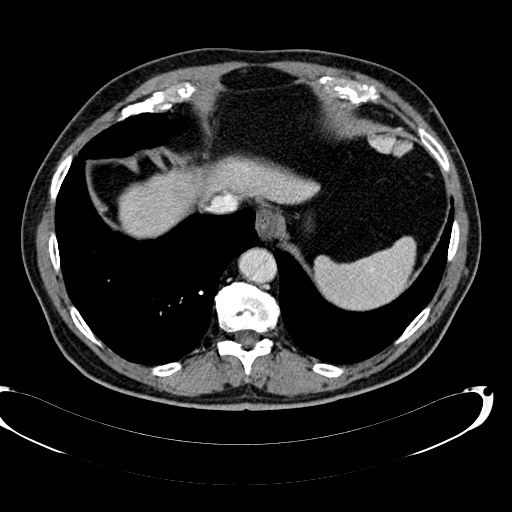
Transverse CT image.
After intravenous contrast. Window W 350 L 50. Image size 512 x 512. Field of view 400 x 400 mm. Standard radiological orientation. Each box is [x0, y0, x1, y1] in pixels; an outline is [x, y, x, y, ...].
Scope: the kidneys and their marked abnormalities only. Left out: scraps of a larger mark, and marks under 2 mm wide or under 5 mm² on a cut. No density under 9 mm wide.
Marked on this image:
The slice lies above the level of the kidney, by roughly 6 cm; no kidney tissue is cut.